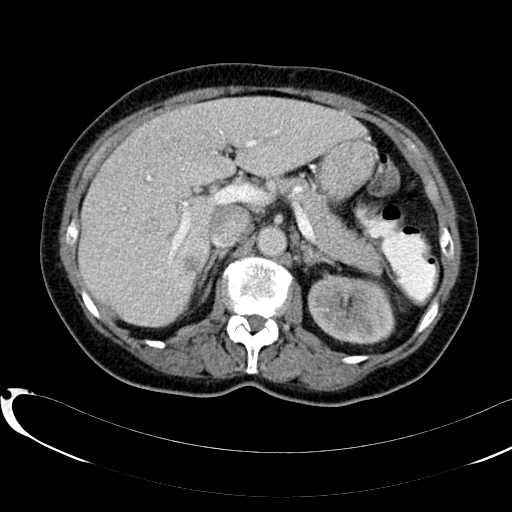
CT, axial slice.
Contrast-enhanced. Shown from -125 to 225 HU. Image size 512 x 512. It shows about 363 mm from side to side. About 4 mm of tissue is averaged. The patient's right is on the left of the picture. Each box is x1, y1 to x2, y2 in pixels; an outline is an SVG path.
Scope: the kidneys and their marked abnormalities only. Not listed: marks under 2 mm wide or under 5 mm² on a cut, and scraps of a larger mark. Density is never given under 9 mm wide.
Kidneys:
The right kidney is not seen on this cut. Left kidney x1=305 y1=273 x2=396 y2=346, cut through its upper third.
The left kidney shows no marked lesion here.